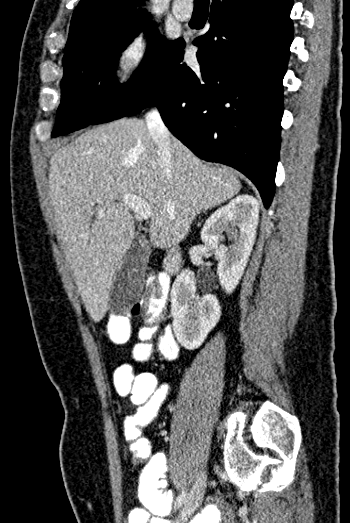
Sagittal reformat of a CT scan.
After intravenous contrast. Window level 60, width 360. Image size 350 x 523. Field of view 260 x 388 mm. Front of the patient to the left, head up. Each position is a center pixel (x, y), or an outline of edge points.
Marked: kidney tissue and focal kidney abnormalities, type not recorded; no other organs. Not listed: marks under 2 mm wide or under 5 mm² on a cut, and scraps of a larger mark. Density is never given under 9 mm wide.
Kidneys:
Right kidney tissue: in two parts, outline (181, 273) (190, 273) (193, 276) (193, 285) (200, 300) (201, 300) (206, 295) (211, 294) (218, 301) (218, 304) (221, 309) (221, 316) (216, 325) (198, 347) (194, 349) (189, 349) (179, 342) (173, 328) (171, 291) (178, 275) and outline (242, 195) (251, 196) (258, 205) (256, 230) (254, 232) (254, 239) (252, 242) (251, 250) (247, 257) (241, 278) (232, 290) (226, 291) (223, 289) (219, 278) (219, 261) (213, 252) (205, 248) (205, 244) (203, 243) (200, 237) (201, 230) (214, 212) (231, 203) (237, 197).
The right kidney shows no marked focal lesion here.